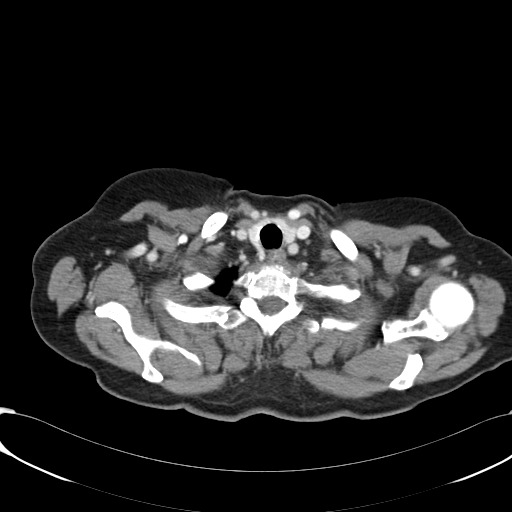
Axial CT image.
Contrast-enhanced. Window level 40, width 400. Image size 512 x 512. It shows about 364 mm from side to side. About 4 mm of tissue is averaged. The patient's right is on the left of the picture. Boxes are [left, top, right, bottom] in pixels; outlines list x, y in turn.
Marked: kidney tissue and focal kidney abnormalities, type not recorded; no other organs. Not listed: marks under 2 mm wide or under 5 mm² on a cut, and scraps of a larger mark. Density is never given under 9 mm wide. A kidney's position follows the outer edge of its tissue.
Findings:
The slice lies above the level of the kidneys, by roughly 28 cm; no kidney tissue is cut.